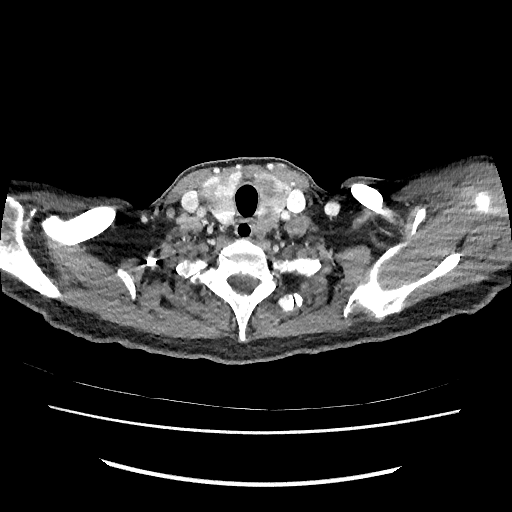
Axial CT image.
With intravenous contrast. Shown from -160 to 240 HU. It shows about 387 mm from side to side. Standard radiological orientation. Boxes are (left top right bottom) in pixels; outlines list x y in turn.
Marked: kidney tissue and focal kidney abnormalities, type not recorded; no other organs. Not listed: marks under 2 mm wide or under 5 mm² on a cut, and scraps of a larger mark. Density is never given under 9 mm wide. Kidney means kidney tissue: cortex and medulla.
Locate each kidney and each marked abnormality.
No kidney is on this slice, which lies about 28 cm above the level of the kidney.